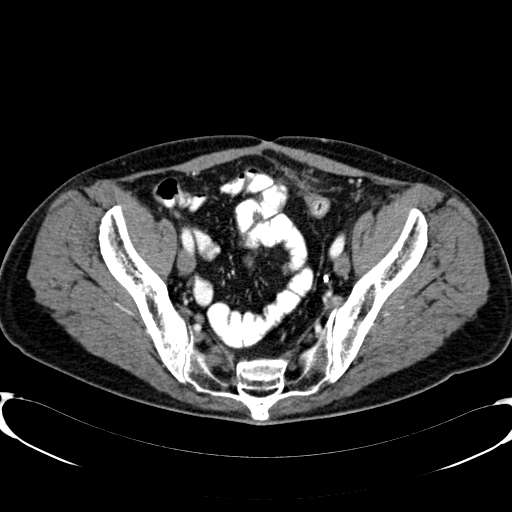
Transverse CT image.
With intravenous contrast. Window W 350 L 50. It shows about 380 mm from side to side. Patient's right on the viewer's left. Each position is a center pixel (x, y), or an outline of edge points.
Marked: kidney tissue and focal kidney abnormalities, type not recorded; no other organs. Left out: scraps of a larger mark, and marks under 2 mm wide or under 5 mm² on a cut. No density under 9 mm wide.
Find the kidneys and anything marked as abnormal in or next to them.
This slice is about 13 cm below the level of the kidneys and shows no kidney.